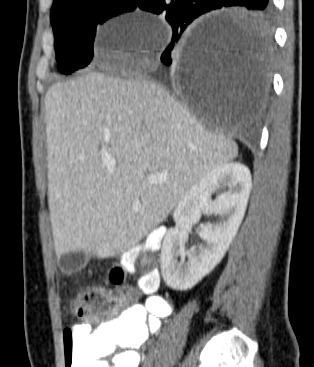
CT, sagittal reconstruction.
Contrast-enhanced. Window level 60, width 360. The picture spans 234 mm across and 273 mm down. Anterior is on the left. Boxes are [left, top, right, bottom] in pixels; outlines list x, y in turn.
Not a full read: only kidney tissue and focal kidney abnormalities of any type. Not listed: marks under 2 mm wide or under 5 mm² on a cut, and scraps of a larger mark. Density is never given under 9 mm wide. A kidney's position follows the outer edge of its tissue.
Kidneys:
Right kidney tissue: [159, 161, 254, 292].
The right kidney shows no marked abnormality here.